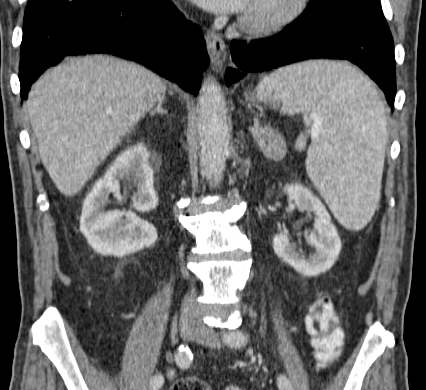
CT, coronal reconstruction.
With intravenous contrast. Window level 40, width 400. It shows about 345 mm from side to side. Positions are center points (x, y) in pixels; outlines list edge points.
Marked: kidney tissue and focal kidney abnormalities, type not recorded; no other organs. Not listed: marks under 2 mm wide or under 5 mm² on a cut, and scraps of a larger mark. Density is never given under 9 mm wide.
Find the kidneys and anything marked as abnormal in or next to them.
Right kidney tissue: outline (134, 144) (142, 144) (147, 148) (155, 151) (154, 154) (149, 155) (148, 163) (156, 169) (154, 186) (158, 203) (156, 207) (148, 211) (137, 211) (136, 215) (146, 222) (149, 222) (155, 226) (158, 233) (157, 239) (150, 246) (142, 248) (132, 255) (127, 255) (125, 257) (104, 257) (92, 248) (80, 229) (80, 215) (82, 207) (87, 196) (95, 186) (95, 182) (125, 148) (128, 146) (132, 146). Left kidney tissue: outline (296, 183) (308, 187) (319, 198) (321, 203) (329, 213) (331, 221) (334, 224) (341, 241) (340, 255) (335, 263) (330, 270) (325, 274) (322, 274) (318, 278) (305, 278) (299, 274) (287, 263) (279, 259) (273, 248) (273, 237) (278, 233) (283, 233) (289, 237) (290, 241) (306, 259) (307, 259) (316, 250) (315, 247) (312, 244) (310, 244) (308, 240) (309, 235) (314, 232) (314, 220) (307, 213) (299, 211) (293, 199) (289, 198) (285, 192) (285, 187) (287, 185) (294, 185).
The right kidney has a focal lesion of 14 x 11 mm, medial upper pole, at center (154, 161); average density 15 HU, near water density.